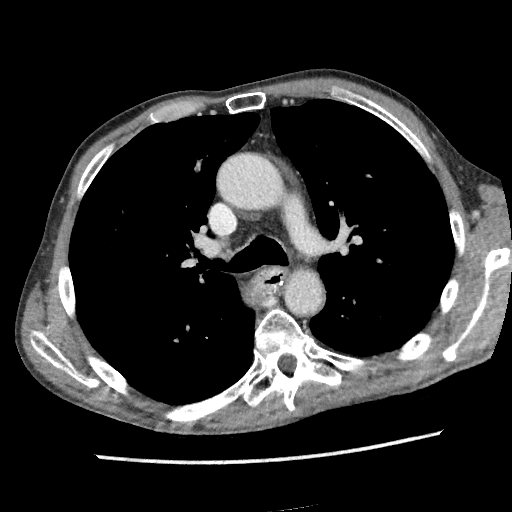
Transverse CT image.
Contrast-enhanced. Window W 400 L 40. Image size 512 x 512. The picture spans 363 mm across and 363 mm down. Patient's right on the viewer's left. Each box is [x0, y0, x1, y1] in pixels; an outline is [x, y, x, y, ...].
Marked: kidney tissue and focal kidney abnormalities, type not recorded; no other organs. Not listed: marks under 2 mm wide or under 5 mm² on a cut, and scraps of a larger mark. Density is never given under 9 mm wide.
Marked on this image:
No kidney is on this slice, which lies about 12 cm above the level of the kidneys.